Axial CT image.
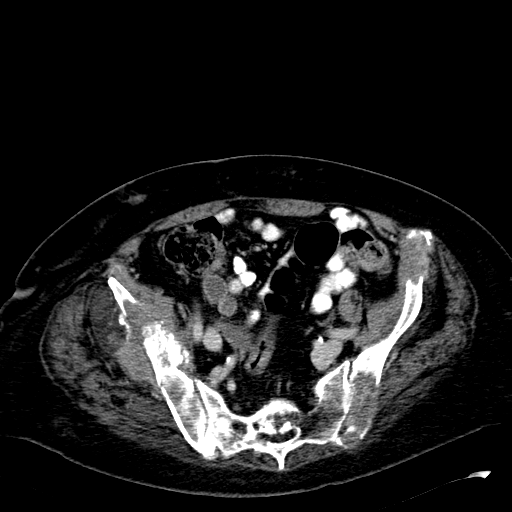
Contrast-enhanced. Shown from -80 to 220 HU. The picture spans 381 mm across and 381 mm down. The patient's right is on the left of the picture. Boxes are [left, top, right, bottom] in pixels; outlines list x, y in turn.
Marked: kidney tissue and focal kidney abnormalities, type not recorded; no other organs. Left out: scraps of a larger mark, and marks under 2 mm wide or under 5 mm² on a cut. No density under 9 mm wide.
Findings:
This slice is about 7 cm below the level of the kidneys and shows no kidney.